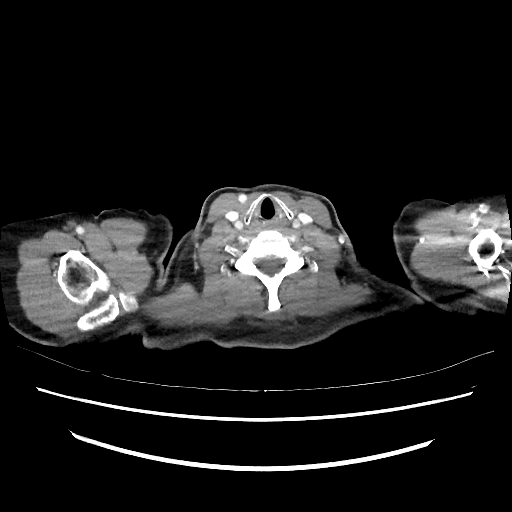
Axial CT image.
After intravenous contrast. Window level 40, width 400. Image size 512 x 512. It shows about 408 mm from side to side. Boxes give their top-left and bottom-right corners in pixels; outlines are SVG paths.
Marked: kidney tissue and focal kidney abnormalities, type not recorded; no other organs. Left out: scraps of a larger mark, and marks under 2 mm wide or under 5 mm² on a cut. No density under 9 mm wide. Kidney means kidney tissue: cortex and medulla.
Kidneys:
No kidney is on this slice, which lies roughly 29 cm above the level of the kidneys.